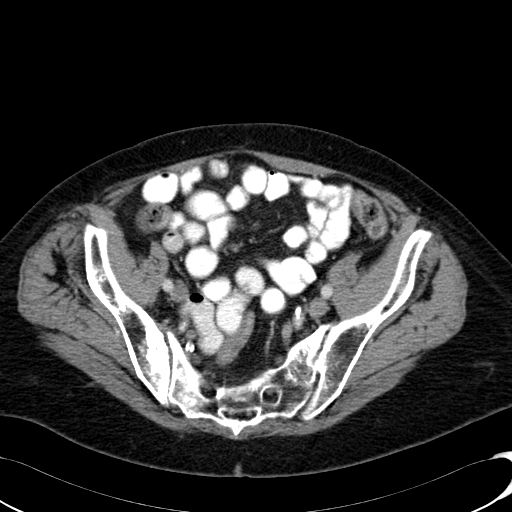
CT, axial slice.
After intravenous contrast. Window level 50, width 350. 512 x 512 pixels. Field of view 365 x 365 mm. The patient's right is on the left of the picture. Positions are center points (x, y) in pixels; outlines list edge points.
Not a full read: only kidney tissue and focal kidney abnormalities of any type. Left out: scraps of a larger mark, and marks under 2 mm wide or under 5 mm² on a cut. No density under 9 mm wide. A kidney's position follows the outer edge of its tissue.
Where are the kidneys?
This slice is roughly 7 cm below the level of the kidneys and shows no kidney.
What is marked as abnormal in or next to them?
None.